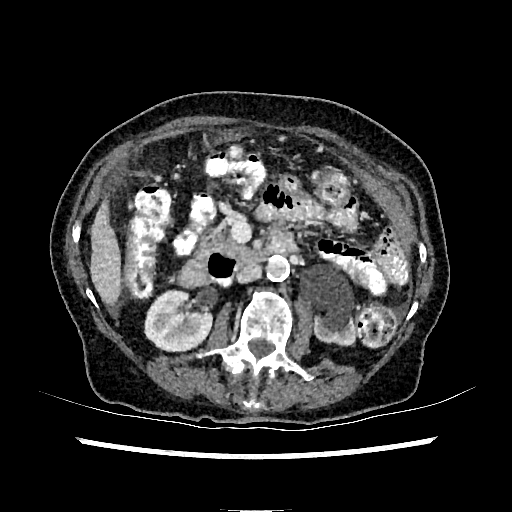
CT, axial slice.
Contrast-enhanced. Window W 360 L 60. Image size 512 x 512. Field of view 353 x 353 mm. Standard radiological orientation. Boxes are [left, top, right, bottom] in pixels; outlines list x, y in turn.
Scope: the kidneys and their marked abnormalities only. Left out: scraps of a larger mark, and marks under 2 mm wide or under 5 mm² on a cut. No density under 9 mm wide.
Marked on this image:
Right kidney tissue: outline [168, 290, 178, 290, 190, 294, 186, 303, 184, 303, 179, 308, 180, 310, 178, 312, 182, 316, 192, 319, 195, 316, 202, 313, 208, 314, 212, 317, 212, 327, 209, 330, 206, 337, 199, 344, 191, 349, 179, 351, 169, 351, 162, 349, 155, 345, 149, 339, 148, 335, 145, 332, 145, 321, 151, 305], cut through its interpolar region. Left kidney tissue: outline [351, 317, 354, 319, 354, 325, 357, 339, 352, 344, 353, 345, 338, 345, 339, 344, 336, 342, 326, 341, 321, 339, 315, 333, 316, 319, 317, 318, 321, 318, 322, 321, 321, 322, 325, 326, 336, 331, 339, 331, 343, 327, 347, 326, 349, 324].
No focal abnormality is marked in either kidney on this image.